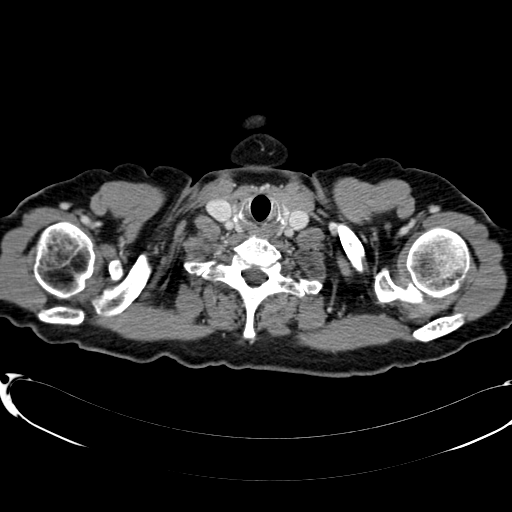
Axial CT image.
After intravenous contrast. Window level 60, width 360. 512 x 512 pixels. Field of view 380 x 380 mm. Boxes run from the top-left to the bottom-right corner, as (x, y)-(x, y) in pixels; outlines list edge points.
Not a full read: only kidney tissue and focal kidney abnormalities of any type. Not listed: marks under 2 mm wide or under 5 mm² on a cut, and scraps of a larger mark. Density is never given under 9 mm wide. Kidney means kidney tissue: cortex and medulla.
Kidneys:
No kidney is on this slice, which lies roughly 30 cm above the level of the kidneys.